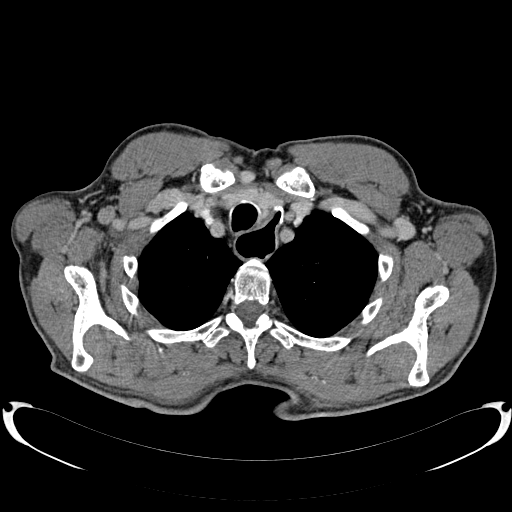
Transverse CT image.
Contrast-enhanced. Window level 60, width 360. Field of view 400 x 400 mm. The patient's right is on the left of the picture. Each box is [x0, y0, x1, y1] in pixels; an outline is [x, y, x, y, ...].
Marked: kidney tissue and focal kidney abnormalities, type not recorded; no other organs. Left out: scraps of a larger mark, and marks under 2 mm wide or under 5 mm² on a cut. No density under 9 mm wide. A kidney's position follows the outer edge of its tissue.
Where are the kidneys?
The slice lies above the level of the kidneys, by about 19 cm; no kidney tissue is cut.
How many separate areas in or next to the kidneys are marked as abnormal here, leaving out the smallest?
None.